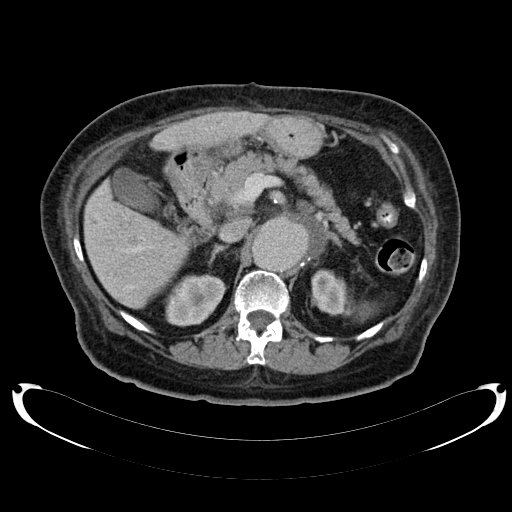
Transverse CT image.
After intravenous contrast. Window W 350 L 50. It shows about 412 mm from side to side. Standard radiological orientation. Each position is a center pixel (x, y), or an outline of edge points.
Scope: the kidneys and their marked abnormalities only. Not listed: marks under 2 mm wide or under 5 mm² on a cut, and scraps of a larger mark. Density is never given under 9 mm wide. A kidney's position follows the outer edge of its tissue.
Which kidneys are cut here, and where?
Right kidney tissue: outline (206, 275) (217, 277) (224, 282) (224, 295) (222, 296) (221, 301) (217, 304) (214, 311) (209, 315) (209, 317) (205, 321) (200, 324) (194, 324) (189, 326) (178, 326) (170, 324) (167, 319) (167, 304) (170, 293) (173, 291) (174, 287) (186, 276), at the level of its upper pole. Left kidney tissue: outline (318, 270) (327, 270) (333, 272) (335, 276) (342, 278) (345, 285) (347, 286) (348, 313) (345, 316) (342, 316) (341, 314) (333, 316) (332, 314) (323, 312) (314, 303) (312, 296) (312, 277) (314, 273); the slice crosses its upper pole.
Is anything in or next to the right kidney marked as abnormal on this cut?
Yes. Right renal abnormality, at center (227, 287); smaller than 5 mm in this plane.
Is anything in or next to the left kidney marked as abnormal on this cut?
None to list on this cut.